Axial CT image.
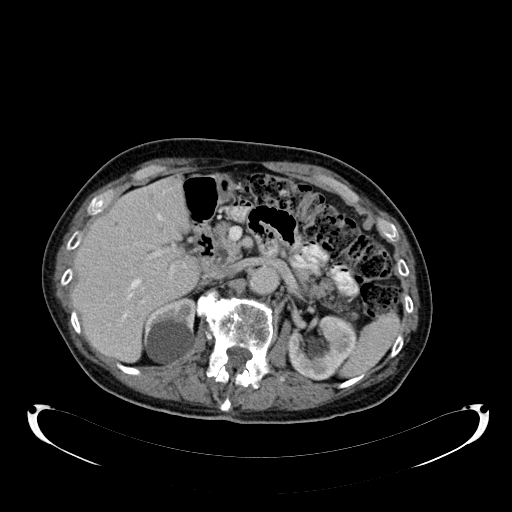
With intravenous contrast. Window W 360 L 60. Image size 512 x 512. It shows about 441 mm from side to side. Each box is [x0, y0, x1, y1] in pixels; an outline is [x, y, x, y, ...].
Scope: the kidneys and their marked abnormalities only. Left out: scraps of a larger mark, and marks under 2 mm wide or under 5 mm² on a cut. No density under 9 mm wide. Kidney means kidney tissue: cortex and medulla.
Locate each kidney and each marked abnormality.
Right kidney tissue: outline [179, 300, 190, 300, 195, 305, 193, 331, 188, 328, 185, 322, 176, 321, 174, 318, 169, 317, 165, 318, 164, 320, 161, 319, 159, 322, 154, 323, 151, 327, 151, 330, 148, 336, 145, 337, 146, 333, 145, 331, 149, 316, 156, 309, 163, 306, 166, 303]; the slice crosses its upper pole. Left kidney tissue: [287, 314, 358, 382].
| Finding | Site and notes | Size | Density | Location |
|---|---|---|---|---|
| lesion, right kidney | posterior part | 44 x 39 mm | about 5 HU inside, near water density | outline [168, 317, 175, 318, 177, 321, 186, 322, 188, 327, 194, 332, 195, 345, 194, 350, 179, 360, 169, 364, 161, 364, 158, 362, 154, 362, 150, 358, 145, 347, 145, 343, 147, 341, 147, 336, 153, 323, 158, 322, 160, 319, 163, 320, 164, 318] |
No focal abnormality is marked in the left kidney on this image.